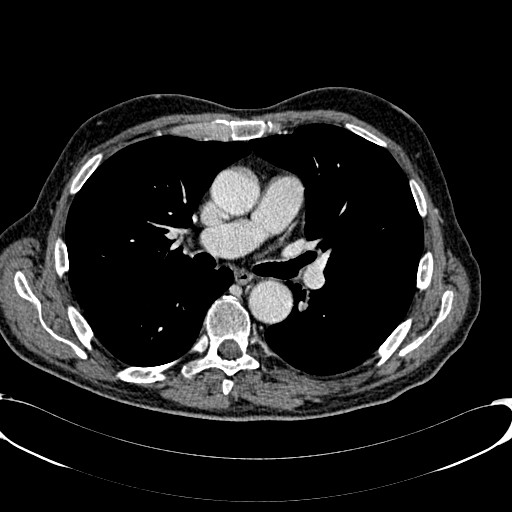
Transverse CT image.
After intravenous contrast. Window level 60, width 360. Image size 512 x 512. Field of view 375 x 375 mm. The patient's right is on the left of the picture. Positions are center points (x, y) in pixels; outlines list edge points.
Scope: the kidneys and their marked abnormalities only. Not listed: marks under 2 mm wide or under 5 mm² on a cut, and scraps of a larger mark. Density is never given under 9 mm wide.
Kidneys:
No kidney is on this slice, which lies roughly 15 cm above the level of the kidneys.